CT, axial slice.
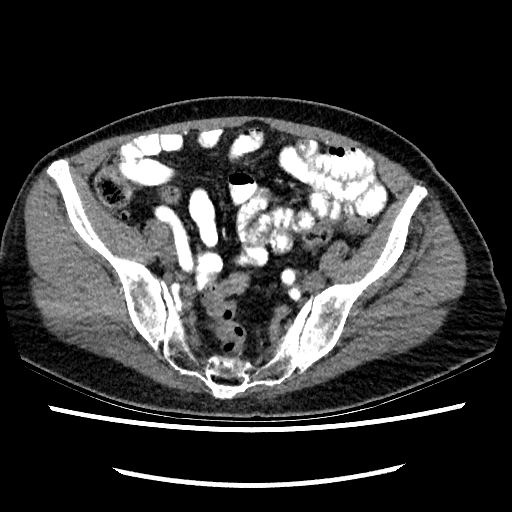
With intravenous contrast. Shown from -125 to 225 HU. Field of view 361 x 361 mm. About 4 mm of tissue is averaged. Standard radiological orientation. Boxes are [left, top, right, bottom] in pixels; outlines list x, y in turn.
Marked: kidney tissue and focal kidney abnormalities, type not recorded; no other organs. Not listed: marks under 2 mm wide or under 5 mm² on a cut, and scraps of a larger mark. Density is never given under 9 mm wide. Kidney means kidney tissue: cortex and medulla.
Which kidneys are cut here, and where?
No kidney is on this slice, which lies about 6 cm below the level of the kidneys.
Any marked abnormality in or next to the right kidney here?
No.
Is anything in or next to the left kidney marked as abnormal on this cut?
No.